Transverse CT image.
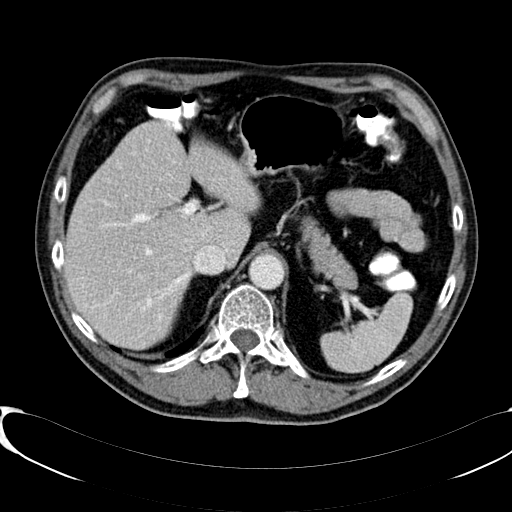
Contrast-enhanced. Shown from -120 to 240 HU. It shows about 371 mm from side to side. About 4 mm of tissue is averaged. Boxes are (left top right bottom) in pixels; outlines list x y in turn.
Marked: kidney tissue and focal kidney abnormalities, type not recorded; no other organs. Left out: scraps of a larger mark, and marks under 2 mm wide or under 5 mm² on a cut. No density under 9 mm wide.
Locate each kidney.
The slice lies above the level of the kidneys, by less than 3 cm; no kidney tissue is cut.
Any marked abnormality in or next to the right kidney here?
No.
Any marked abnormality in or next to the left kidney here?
No.